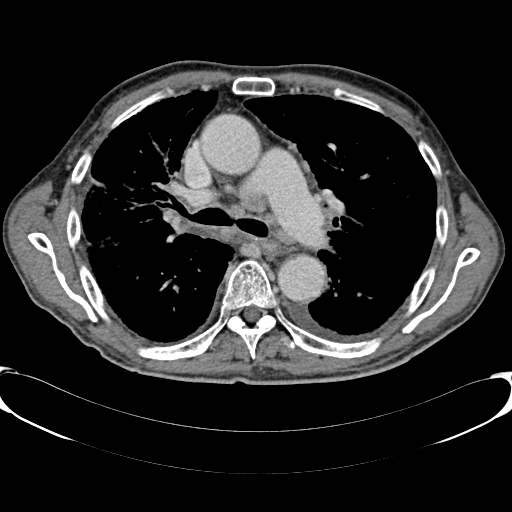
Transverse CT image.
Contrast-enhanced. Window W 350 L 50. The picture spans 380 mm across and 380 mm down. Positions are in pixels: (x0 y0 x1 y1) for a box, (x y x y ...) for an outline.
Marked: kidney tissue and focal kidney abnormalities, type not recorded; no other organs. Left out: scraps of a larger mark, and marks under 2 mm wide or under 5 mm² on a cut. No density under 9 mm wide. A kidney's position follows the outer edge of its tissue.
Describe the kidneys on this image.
This slice is about 16 cm above the level of the kidneys and shows no kidney.